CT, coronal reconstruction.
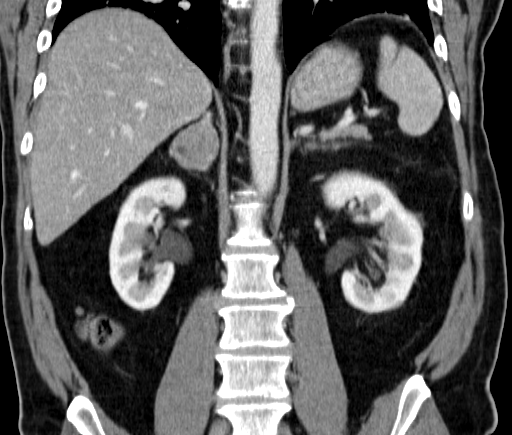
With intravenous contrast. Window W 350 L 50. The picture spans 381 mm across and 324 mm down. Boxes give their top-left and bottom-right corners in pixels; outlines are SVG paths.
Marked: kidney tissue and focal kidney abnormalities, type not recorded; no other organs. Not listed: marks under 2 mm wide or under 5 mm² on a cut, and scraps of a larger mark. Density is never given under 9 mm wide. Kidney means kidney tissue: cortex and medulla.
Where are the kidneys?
The right renal parenchyma is at x1=107 y1=177 x2=186 y2=312. Left kidney tissue: x1=322 y1=170 x2=425 y2=317.
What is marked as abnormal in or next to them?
No focal lesion is recorded in either kidney on this cut.